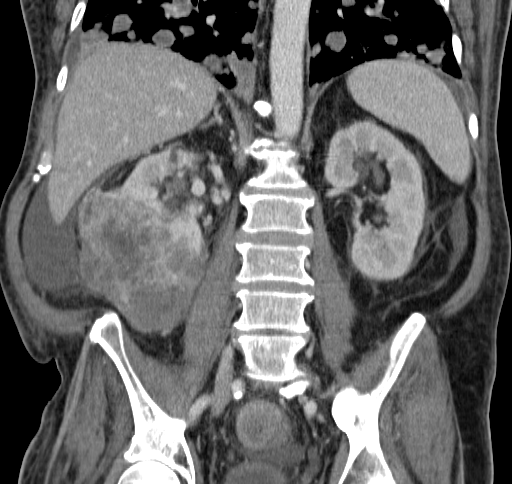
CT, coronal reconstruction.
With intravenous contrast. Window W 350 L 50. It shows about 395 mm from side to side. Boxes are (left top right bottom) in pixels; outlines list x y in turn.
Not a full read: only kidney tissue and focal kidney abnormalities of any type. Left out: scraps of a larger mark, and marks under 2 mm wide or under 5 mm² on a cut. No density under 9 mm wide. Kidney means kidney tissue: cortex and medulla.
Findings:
Right kidney tissue: in two parts, outline (170 148 171 151 169 161 171 163 177 162 179 158 177 150 187 150 190 152 194 152 198 154 198 159 182 169 174 171 162 181 158 186 158 202 148 202 145 200 127 198 128 194 125 190 124 183 138 162 149 154 156 153) and outline (169 212 187 213 191 215 198 222 205 241 200 245 192 245 186 239 181 237 177 237 178 233 174 231 170 226 165 225 168 221 166 218 168 216). Left kidney (323 118 427 283).
Focal lesion of the right kidney, 124 mm, outline (122 186 126 186 128 198 164 203 164 206 169 213 166 218 169 220 164 224 171 226 175 231 177 231 178 237 186 238 193 245 199 245 203 241 208 241 206 245 209 249 208 256 204 264 207 268 207 273 204 277 204 283 192 288 196 290 196 295 194 297 196 301 193 302 182 312 184 315 181 318 184 319 170 331 151 331 150 333 137 331 132 325 130 325 127 322 126 318 121 315 122 310 115 304 107 301 107 296 89 292 87 291 89 288 86 284 78 284 76 280 81 273 81 271 77 264 80 261 79 252 82 248 80 245 82 238 77 235 78 223 76 220 76 210 81 204 80 201 82 197 86 194 92 194 95 192 108 192 111 189 119 188); about 50 HU inside, hypodense to the adjacent parenchyma (115 HU). 10 mm focal lesion of the right kidney, at (167 149 180 164).
No focal lesion is recorded in the left kidney on this cut.
Impression: two marked focal lesions on this image; the largest, on the right, measures 124 mm.